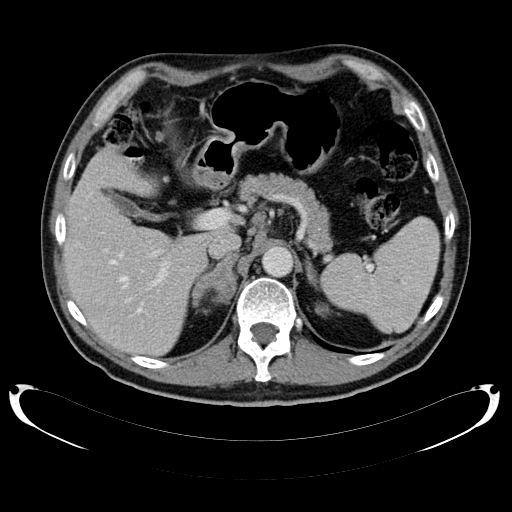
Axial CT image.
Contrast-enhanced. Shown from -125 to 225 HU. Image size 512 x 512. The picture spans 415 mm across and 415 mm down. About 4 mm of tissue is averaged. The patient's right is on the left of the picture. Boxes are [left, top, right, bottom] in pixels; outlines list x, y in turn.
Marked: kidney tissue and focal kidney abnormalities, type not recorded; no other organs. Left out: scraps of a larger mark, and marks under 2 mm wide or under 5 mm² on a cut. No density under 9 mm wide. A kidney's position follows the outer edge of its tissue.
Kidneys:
This slice is less than 3 cm above the level of the kidneys and shows no kidney.